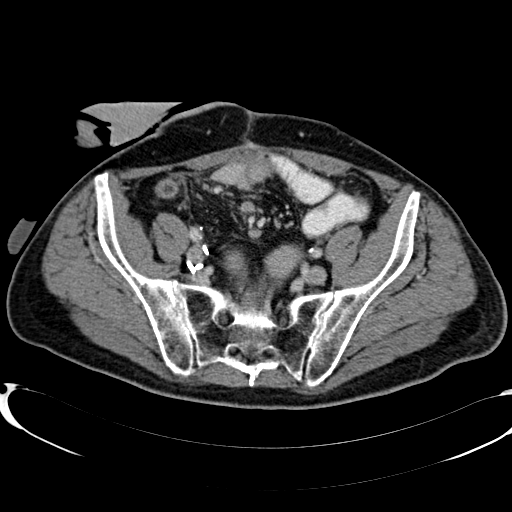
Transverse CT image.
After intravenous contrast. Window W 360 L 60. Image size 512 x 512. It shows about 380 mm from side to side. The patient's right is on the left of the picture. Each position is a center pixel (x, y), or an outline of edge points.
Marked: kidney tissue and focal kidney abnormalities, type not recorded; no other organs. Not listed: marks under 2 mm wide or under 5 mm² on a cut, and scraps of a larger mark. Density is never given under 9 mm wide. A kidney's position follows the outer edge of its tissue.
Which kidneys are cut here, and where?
The slice lies below the level of the kidney, by about 7 cm; no kidney tissue is cut.
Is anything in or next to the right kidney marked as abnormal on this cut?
No.
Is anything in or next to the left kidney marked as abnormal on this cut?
No.